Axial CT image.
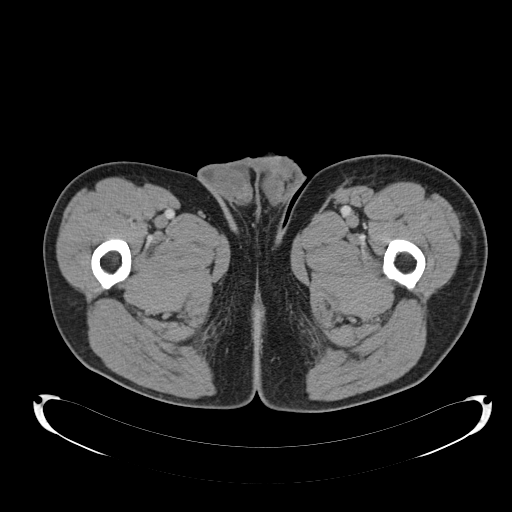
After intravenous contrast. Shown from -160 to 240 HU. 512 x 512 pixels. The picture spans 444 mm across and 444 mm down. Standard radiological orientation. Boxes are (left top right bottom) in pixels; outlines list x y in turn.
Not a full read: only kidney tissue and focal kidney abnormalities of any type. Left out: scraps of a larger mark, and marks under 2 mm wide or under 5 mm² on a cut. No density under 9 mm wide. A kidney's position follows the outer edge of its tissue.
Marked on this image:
The slice lies below the level of the kidneys, by roughly 26 cm; no kidney tissue is cut.